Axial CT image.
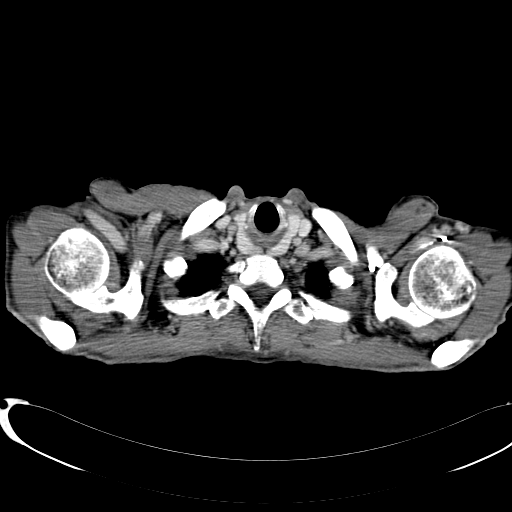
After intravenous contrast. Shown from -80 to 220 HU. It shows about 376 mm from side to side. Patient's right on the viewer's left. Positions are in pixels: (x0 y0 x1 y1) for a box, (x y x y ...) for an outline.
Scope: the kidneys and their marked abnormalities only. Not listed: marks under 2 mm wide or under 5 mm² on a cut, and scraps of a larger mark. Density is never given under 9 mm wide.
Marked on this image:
No kidney is on this slice, which lies about 26 cm above the level of the kidneys.